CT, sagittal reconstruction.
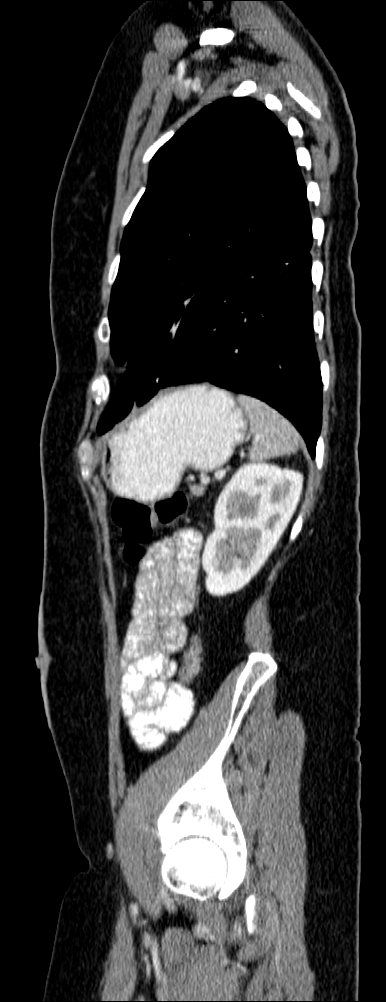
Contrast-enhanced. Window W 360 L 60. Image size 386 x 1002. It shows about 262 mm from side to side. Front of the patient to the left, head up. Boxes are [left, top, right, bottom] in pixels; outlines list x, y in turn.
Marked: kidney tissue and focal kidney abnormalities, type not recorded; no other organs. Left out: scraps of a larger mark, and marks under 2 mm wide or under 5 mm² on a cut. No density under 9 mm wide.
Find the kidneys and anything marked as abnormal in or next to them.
Left kidney tissue: outline [249, 463, 271, 463, 283, 470, 293, 470, 295, 472, 298, 472, 303, 477, 303, 486, 300, 493, 300, 500, 296, 505, 295, 512, 288, 522, 273, 552, 255, 576, 238, 591, 235, 591, 226, 596, 213, 596, 207, 591, 207, 582, 205, 580, 203, 556, 206, 541, 216, 524, 214, 516, 215, 503, 219, 498, 223, 488, 239, 468].
No focal abnormality is recorded in the left kidney on this cut.